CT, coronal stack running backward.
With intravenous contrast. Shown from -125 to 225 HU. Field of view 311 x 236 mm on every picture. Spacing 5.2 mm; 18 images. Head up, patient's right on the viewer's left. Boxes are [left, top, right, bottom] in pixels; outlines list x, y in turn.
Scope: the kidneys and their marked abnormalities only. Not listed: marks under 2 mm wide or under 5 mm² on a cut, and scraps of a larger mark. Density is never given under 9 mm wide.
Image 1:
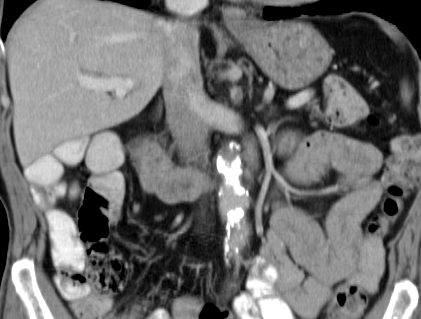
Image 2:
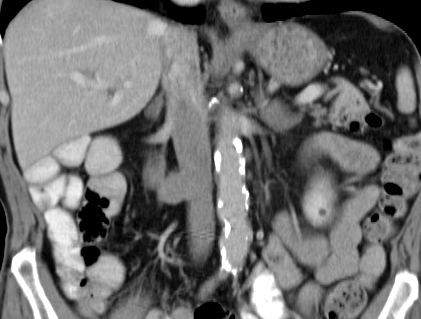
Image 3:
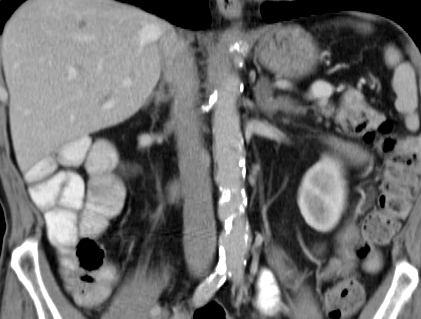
Left kidney: first seen on image 2. Image 2: left kidney [301, 171, 338, 227]. The left kidney has a focal lesion of 0.6 x 0.6 cm, anterior lower pole, on image 2 at [317, 208, 328, 218]. A focal lesion on the right continues beyond image 3.
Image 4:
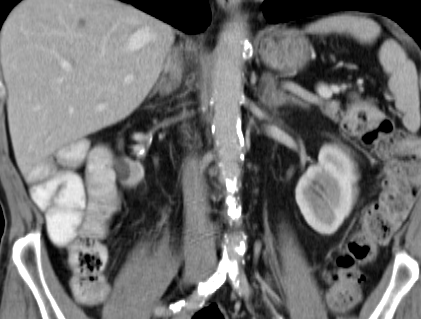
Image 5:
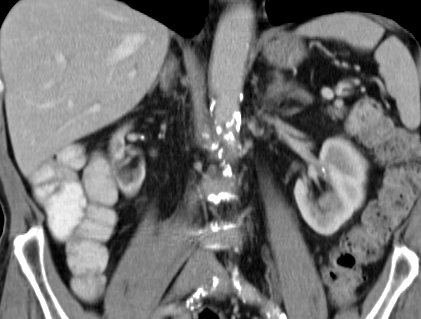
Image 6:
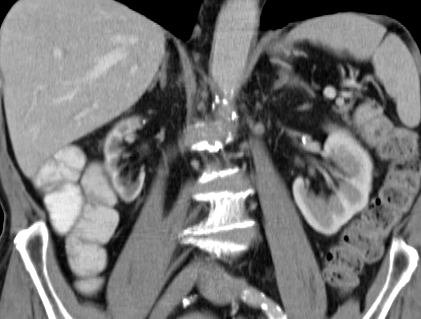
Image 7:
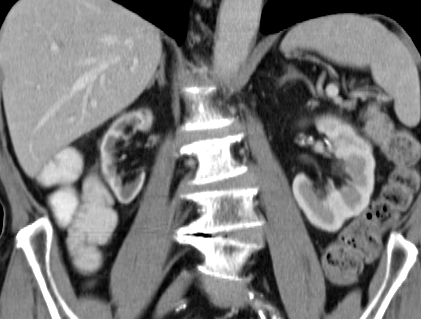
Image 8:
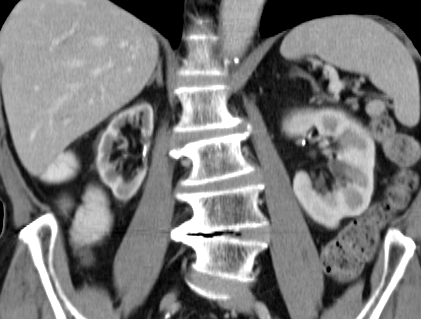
The right kidney comes into view on image 4. On image 8, right kidney [95, 100, 156, 203] and left kidney [281, 106, 377, 230]. Focal lesion of the right kidney, anterior lower pole, 2.0 x 1.3 cm, seen from image 3 to 5; on image 4 it is at [110, 156, 131, 184]; mean about 10 HU, close to water in density.
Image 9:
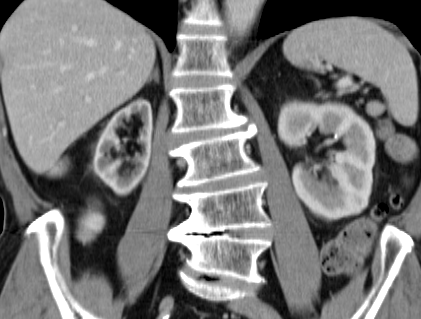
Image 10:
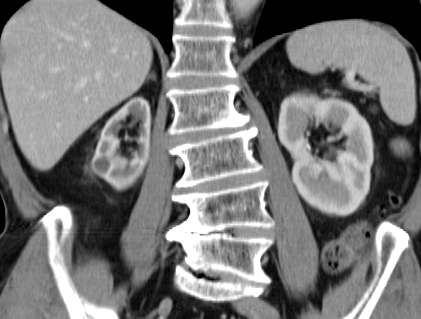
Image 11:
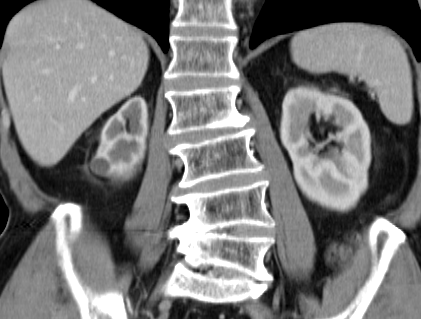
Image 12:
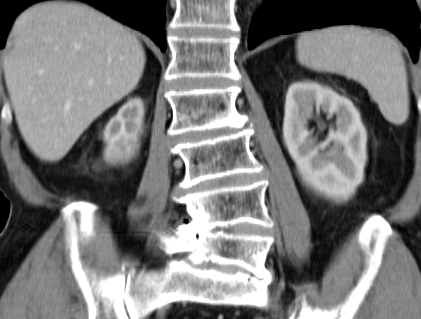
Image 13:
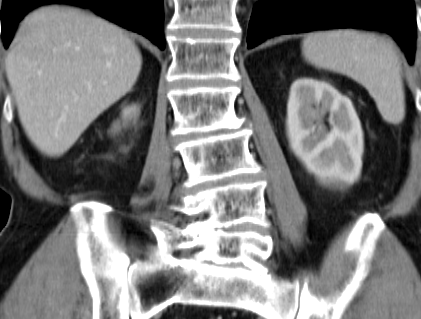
Image 11: right kidney outline [135, 95, 142, 96, 144, 98, 148, 108, 147, 142, 140, 163, 127, 177, 118, 183, 109, 175, 111, 168, 109, 162, 103, 157, 97, 157, 96, 155, 101, 142, 104, 126, 106, 125, 107, 121, 127, 100] and left kidney [279, 84, 373, 213]. The right kidney has a focal lesion of 1.5 x 1.4 cm, posterolateral part, at the junction of the lower pole and interpolar region, on images 10 to 12, widest on image 11 at [89, 155, 112, 177]; about 15 HU inside, near water density. The right kidney ends on image 13.
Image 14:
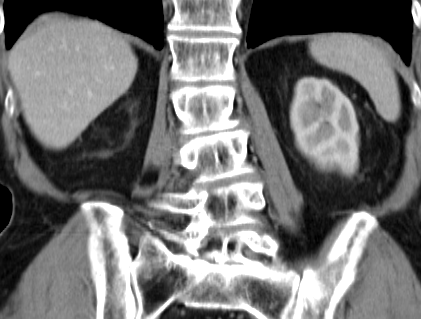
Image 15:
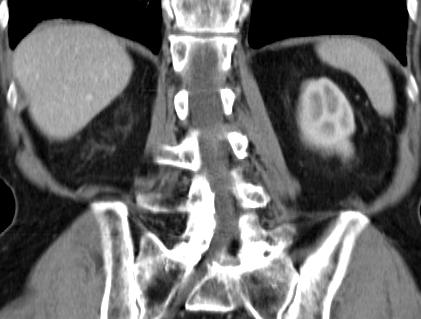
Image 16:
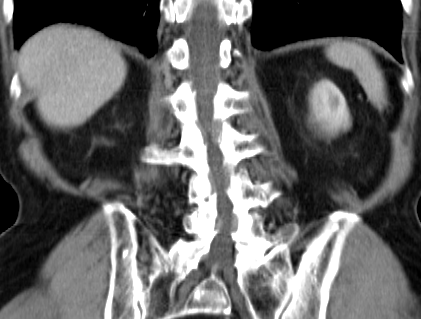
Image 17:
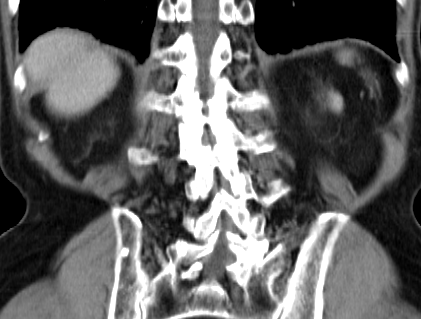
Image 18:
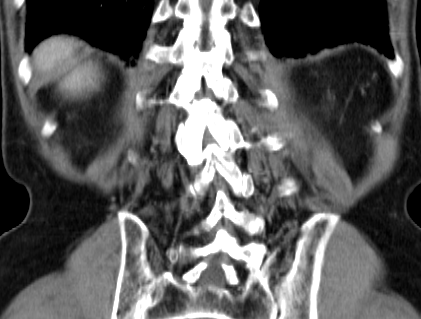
Image 16: left kidney [308, 77, 353, 136]. No focal lesion is marked on images 14 to 18. The left kidney ends on image 17.
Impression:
Right kidney: about 8.5 cm long, about 50 mL of kidney tissue, two marked focal lesions.
Left kidney: about 13 cm long, about 210 mL of kidney tissue, one marked focal lesion.